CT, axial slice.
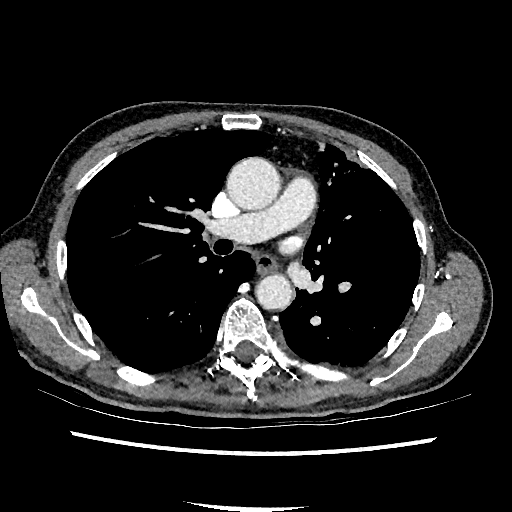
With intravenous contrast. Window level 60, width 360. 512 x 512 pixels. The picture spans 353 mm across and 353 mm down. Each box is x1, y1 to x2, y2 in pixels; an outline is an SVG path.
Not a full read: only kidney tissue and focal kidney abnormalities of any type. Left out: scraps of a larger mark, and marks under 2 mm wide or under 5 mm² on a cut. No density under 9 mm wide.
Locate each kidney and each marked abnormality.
The slice lies above the level of the kidneys, by roughly 14 cm; no kidney tissue is cut.